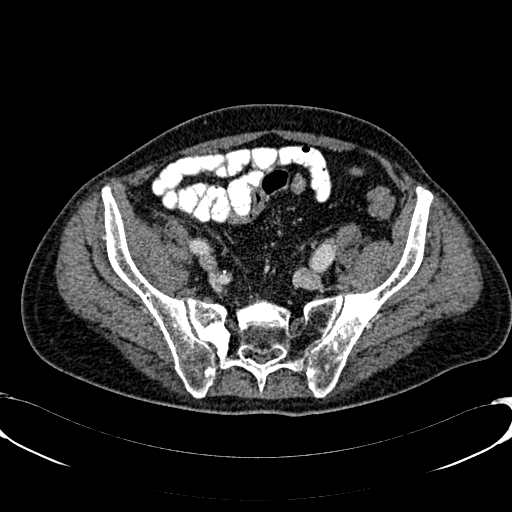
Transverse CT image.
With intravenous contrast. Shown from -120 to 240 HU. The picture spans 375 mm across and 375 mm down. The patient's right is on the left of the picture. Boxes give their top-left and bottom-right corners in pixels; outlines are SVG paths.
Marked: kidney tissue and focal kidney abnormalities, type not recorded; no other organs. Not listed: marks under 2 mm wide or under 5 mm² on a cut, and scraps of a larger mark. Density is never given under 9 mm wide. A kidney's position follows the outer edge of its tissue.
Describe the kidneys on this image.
The slice lies below the level of the kidneys, by about 10 cm; no kidney tissue is cut.